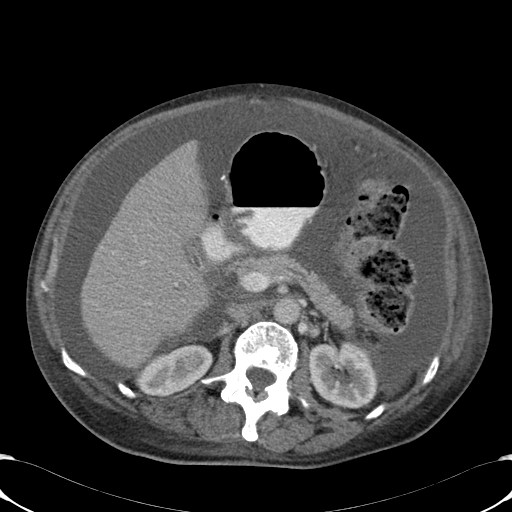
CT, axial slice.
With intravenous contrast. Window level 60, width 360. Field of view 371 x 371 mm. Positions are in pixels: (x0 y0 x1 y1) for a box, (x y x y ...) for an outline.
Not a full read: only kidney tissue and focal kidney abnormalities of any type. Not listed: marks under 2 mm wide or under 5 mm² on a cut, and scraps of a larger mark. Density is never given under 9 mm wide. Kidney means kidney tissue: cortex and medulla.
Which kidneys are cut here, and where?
Right kidney (136 344 215 398); the slice crosses its upper third. The left renal parenchyma is at (308 341 376 410), at the level of its upper third.
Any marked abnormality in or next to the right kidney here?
No. No lesion is recorded in the right kidney on this cut.
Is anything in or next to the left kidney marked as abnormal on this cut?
No. No lesion is recorded in the left kidney on this cut.